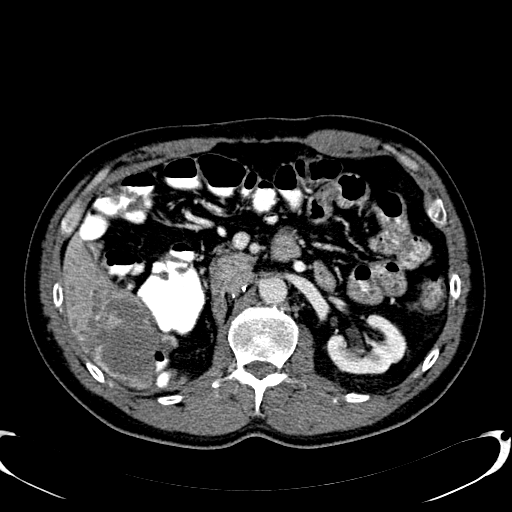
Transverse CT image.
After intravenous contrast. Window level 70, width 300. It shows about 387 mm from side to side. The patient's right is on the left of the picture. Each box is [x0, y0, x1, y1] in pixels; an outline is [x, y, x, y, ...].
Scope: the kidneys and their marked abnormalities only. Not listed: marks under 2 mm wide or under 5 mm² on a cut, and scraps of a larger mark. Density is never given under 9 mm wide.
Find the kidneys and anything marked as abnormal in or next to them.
The right renal fossa holds no kidney. Left kidney tissue: [326, 313, 408, 376], at the level of its interpolar region.
The left kidney shows no marked lesion here.